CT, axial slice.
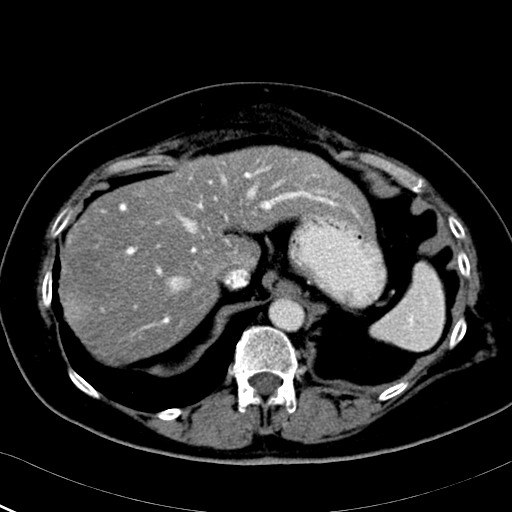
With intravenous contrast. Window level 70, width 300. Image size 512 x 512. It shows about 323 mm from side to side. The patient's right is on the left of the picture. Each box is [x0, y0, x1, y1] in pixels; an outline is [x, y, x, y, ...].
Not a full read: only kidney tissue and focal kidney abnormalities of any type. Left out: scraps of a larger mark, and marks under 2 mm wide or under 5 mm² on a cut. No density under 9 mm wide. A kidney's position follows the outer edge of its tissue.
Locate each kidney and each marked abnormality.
No kidney is on this slice, which lies roughly 3 cm above the level of the kidneys.